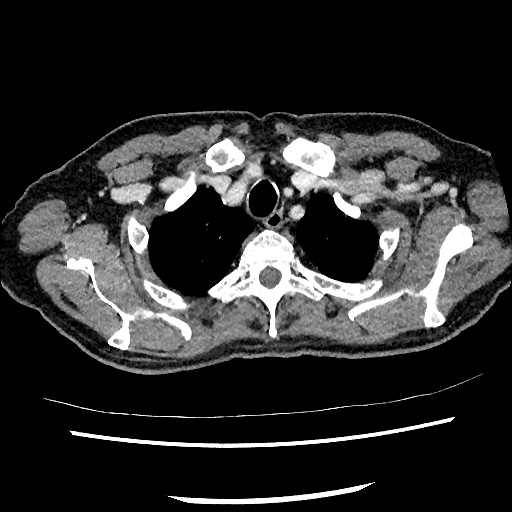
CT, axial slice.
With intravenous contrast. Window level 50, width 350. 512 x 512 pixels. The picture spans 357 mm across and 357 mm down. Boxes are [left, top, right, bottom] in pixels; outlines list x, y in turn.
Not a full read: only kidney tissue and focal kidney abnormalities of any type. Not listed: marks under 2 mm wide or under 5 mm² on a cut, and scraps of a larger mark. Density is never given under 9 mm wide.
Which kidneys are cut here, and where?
No kidney is on this slice, which lies about 23 cm above the level of the kidneys.
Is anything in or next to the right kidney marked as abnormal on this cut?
No.
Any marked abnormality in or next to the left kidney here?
No.